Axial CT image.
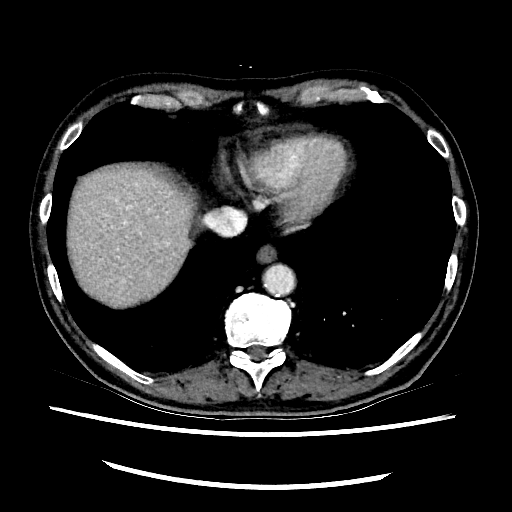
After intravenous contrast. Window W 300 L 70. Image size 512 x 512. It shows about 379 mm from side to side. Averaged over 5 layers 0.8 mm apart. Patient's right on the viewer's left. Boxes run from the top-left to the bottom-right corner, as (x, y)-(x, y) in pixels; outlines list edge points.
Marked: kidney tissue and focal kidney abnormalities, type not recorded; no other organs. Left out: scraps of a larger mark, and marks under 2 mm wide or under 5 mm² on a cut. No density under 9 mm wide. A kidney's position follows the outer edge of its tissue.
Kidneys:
No kidney is on this slice, which lies roughly 6 cm above the level of the kidneys.